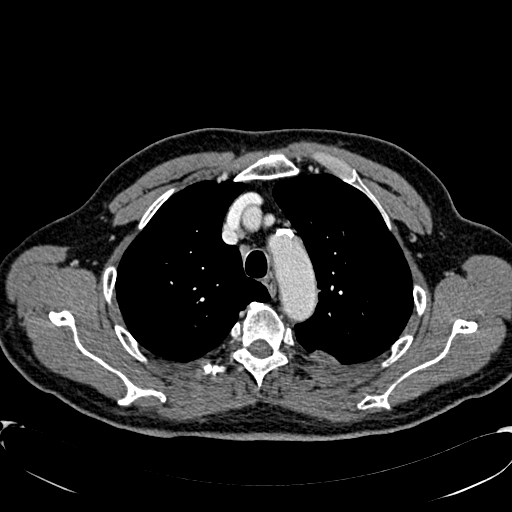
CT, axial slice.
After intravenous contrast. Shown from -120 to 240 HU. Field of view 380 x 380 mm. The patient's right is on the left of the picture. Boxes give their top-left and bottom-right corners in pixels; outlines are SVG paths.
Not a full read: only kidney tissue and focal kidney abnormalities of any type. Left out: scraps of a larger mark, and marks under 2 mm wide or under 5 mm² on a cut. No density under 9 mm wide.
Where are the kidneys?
This slice is about 21 cm above the level of the kidney and shows no kidney.
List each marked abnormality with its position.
None.